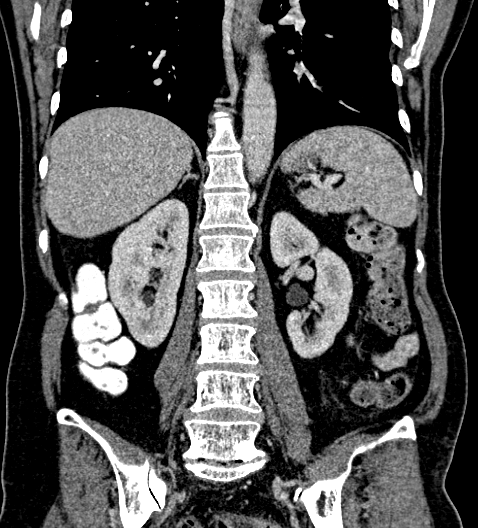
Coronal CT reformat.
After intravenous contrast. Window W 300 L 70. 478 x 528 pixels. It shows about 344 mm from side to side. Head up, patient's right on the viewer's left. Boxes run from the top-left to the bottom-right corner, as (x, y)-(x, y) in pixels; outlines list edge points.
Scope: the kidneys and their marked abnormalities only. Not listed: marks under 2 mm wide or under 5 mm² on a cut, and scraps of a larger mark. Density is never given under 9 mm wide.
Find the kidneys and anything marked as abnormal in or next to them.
Right kidney (106, 196)-(191, 350). Left kidney tissue: (268, 209)-(355, 360).
The left kidney has a lesion of 6 by 4 mm, lower third, at (306, 335)-(316, 342).